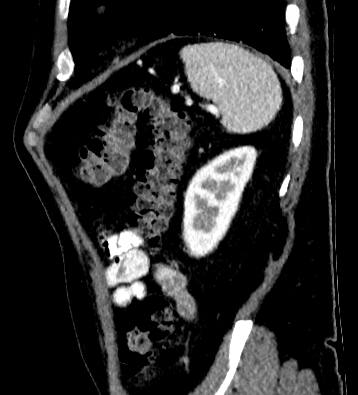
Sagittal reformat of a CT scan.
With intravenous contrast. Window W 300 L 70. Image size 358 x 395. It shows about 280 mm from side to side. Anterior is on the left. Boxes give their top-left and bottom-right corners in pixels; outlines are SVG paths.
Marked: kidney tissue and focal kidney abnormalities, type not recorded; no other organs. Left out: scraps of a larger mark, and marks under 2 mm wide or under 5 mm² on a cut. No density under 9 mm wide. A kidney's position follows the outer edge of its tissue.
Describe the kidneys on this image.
The left renal parenchyma is at x1=181 y1=144 x2=258 y2=260.
No focal abnormality is marked in the left kidney on this image.